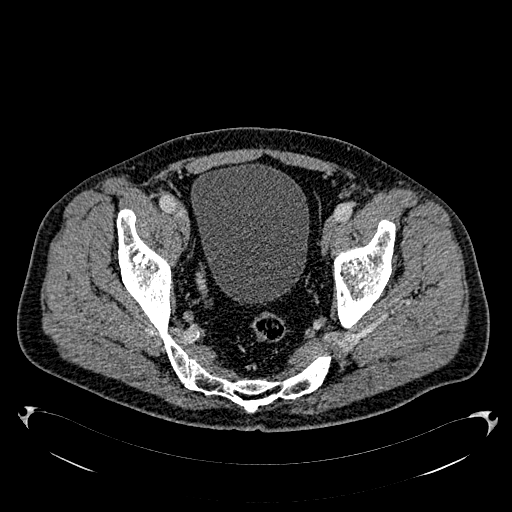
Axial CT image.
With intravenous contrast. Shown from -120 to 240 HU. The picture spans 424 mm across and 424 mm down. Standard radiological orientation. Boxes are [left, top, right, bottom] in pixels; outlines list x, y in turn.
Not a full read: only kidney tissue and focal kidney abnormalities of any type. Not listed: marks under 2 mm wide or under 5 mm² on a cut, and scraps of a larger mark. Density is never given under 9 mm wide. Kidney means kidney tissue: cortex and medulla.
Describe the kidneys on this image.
This slice is about 13 cm below the level of the kidney and shows no kidney.